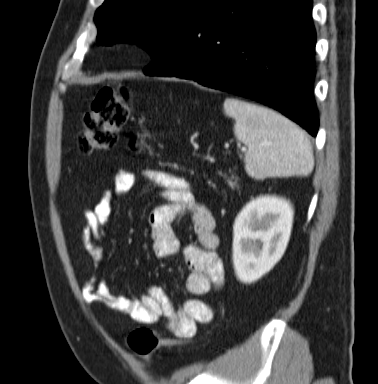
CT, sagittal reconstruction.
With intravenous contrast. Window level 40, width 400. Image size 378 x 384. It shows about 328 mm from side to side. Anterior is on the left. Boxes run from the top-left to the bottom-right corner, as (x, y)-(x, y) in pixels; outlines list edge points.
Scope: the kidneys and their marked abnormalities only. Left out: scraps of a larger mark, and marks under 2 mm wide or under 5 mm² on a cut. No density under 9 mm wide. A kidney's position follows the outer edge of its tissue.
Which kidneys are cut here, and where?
Left kidney (230, 193)-(296, 285).
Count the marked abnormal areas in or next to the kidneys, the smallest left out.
None.
No focal abnormality is marked in the left kidney on this image.